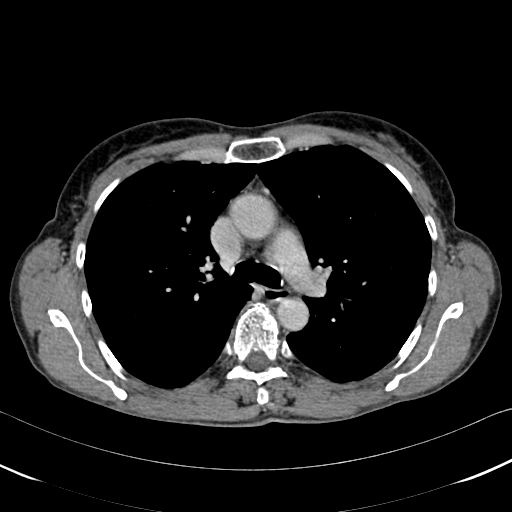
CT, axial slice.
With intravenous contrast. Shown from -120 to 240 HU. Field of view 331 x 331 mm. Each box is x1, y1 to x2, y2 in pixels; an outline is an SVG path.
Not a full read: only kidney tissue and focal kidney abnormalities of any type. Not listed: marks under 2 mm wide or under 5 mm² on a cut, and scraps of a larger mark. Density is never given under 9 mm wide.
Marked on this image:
No kidney is on this slice, which lies about 16 cm above the level of the kidneys.